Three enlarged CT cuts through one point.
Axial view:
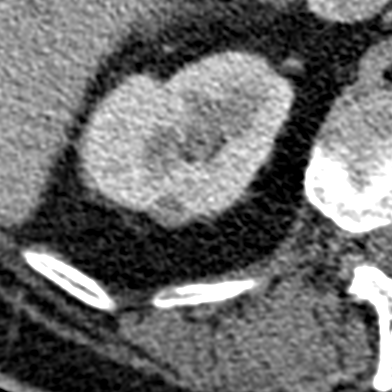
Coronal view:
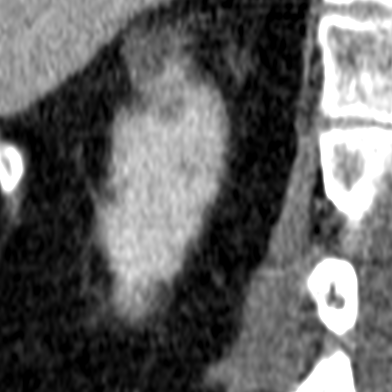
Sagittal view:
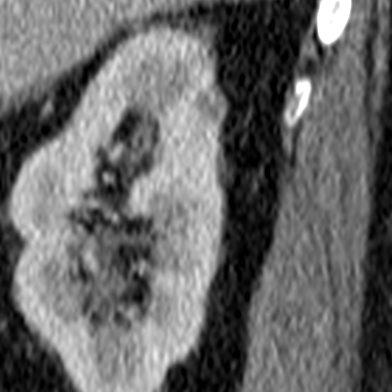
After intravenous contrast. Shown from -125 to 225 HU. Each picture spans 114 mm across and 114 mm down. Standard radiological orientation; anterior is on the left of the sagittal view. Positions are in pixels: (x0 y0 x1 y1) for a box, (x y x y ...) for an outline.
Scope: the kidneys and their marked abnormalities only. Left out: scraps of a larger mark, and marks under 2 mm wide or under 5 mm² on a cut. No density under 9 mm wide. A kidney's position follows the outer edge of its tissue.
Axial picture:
Right kidney tissue: outline (225 52 247 52 250 55 258 55 261 60 275 69 290 84 293 92 293 108 288 110 285 124 280 129 276 142 271 144 271 152 263 163 262 170 254 175 245 195 239 196 231 204 225 204 220 209 186 224 187 214 184 206 171 196 157 196 150 203 150 211 145 212 143 210 133 210 123 204 115 204 109 201 103 193 98 193 88 180 88 172 83 170 83 140 88 137 88 129 94 120 94 112 100 103 105 101 105 98 114 87 120 86 128 78 168 80 174 77 179 69 185 69 193 64 206 61 210 55 221 55); the slice crosses its upper pole.
- The right kidney has a focal lesion of 12 mm, posterior part, at (148 194 189 228).
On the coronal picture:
Right kidney tissue: outline (170 60 173 60 178 69 184 72 191 84 209 94 221 118 230 124 223 154 226 163 226 176 212 181 214 192 204 206 197 233 187 243 186 248 179 253 174 269 167 276 156 282 148 291 139 296 130 296 122 289 121 279 114 268 104 237 104 222 101 217 113 196 111 193 111 181 118 150 119 127 123 120 132 112 139 110 145 102 149 105 147 114 159 121 171 121 183 114 187 99 177 90 163 89 156 94 150 94 151 88 157 84 168 67 167 62).
- The right kidney has a focal lesion of 18 mm, upper pole, at (119 22 168 88).
- 12 mm focal lesion of the right kidney, upper pole, at (146 89 189 124).
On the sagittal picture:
Right kidney tissue: outline (163 27 184 29 191 34 209 34 212 36 213 85 211 90 199 93 196 98 196 104 201 114 208 120 221 124 221 187 224 196 224 218 218 260 210 277 206 294 203 328 187 359 182 363 176 364 165 376 160 391 78 391 70 382 60 355 53 352 38 338 31 326 25 321 19 309 16 278 24 243 10 217 10 195 21 171 40 149 47 146 60 135 71 120 86 91 92 86 108 62 138 34 148 29).
10 mm focal lesion of the right kidney, posterior upper pole, at (194 89 228 123).
Axial (148 194 189 228), coronal (146 89 189 124) and sagittal (194 89 228 123) show the same focal lesion: right kidney, posterior upper pole, 11 mm wide, 9 mm deep and 9 mm tall on these cuts.